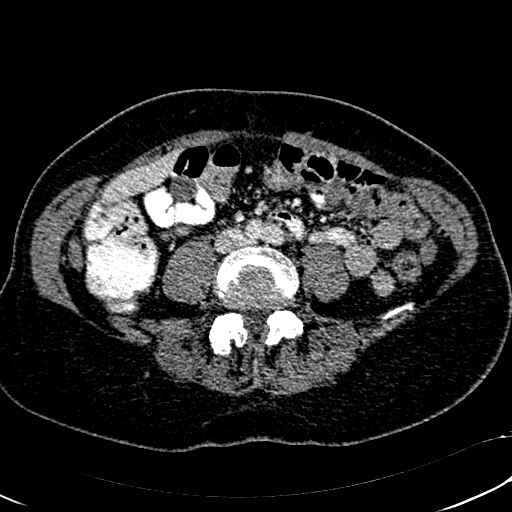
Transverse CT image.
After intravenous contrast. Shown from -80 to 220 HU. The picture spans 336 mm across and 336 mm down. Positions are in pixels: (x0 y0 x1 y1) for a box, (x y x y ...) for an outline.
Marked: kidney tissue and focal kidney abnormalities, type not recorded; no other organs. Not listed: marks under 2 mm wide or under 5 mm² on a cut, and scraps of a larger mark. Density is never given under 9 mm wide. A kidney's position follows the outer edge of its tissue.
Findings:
This slice is less than 3 cm below the level of the kidneys and shows no kidney.